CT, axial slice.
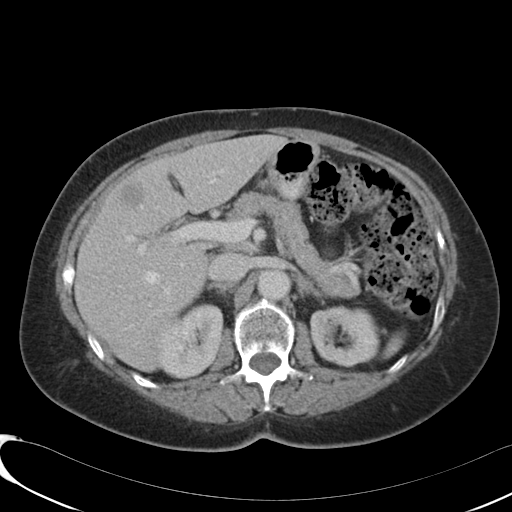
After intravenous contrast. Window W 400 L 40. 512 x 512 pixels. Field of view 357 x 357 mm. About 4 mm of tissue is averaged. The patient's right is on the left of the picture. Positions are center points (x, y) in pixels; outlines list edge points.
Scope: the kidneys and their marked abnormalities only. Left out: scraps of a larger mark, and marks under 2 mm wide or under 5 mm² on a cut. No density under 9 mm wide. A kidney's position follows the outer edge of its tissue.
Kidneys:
Right kidney tissue: outline (198, 305) (212, 305) (213, 307) (218, 308) (221, 311) (222, 330) (218, 351) (216, 352) (216, 357) (207, 369) (203, 370) (198, 375) (185, 378) (169, 376) (162, 369) (161, 362) (158, 359) (159, 340) (161, 339) (162, 333) (166, 328) (171, 326) (176, 320) (183, 317) (192, 308) (197, 307), cut through its upper pole. Left kidney tissue: outline (334, 307) (343, 307) (347, 308) (348, 310) (364, 310) (367, 311) (373, 318) (374, 325) (377, 327) (377, 332) (379, 333) (379, 344) (377, 345) (376, 356) (373, 359) (369, 361) (364, 361) (363, 363) (358, 363) (354, 366) (341, 366) (334, 363) (333, 361) (324, 359) (318, 353) (313, 343) (313, 337) (311, 336) (311, 317) (317, 311) (327, 310) (328, 308), cut through its upper pole.
No abnormality is recorded in either kidney on this cut.